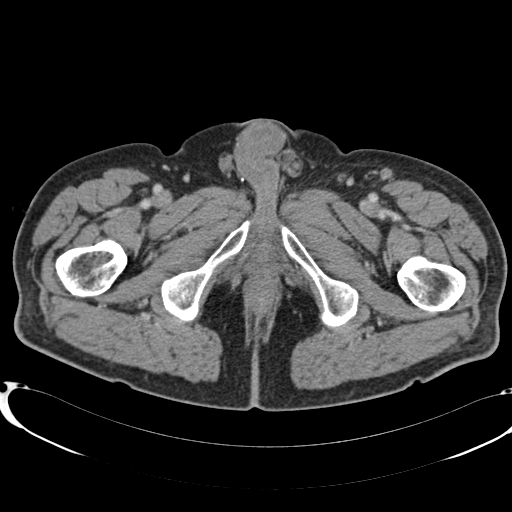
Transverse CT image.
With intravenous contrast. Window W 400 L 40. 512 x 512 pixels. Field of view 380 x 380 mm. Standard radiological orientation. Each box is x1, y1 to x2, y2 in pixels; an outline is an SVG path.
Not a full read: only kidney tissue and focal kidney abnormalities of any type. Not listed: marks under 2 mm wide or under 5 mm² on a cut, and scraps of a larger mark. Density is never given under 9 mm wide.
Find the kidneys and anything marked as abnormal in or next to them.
No kidney is on this slice, which lies about 20 cm below the level of the kidney.